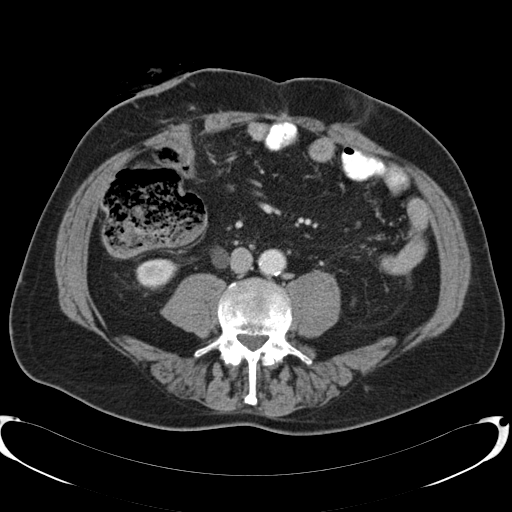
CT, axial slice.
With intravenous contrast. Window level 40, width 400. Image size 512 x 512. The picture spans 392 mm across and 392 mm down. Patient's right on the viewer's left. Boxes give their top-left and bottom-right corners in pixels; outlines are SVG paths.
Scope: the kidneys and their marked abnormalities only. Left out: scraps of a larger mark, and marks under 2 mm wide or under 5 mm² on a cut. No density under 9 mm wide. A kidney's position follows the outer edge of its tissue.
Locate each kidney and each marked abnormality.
Right kidney tissue: outline M150 260H170L173 264H175L176 269L174 276L165 285L158 287H149L142 285L140 281L138 280L137 273L138 268L146 261Z, at the level of its lower pole. No left kidney on this image.
No focal abnormality is marked in the right kidney on this image.